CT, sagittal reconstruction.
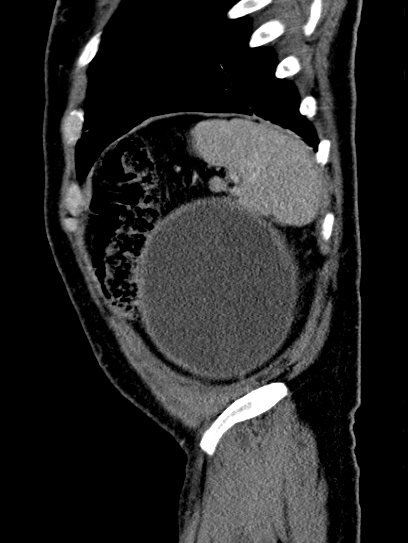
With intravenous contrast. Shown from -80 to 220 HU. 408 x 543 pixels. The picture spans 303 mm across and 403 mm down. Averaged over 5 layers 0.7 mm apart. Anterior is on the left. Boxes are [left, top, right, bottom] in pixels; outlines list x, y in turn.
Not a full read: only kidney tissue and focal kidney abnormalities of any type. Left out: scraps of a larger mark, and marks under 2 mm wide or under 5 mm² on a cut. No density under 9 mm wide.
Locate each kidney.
Left kidney tissue: outline [270, 226, 274, 226, 282, 231, 288, 242, 288, 244, 294, 252, 298, 260, 299, 268, 295, 281, 292, 278, 292, 274, 286, 256, 281, 246, 271, 232, 269, 227].
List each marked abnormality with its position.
The left kidney has a focal lesion of 135 by 115 mm, outline [201, 199, 220, 199, 228, 201, 264, 221, 282, 246, 292, 273, 294, 291, 294, 320, 286, 343, 281, 351, 262, 367, 247, 374, 239, 376, 237, 378, 203, 378, 197, 374, 191, 373, 189, 370, 169, 360, 163, 353, 158, 350, 148, 326, 142, 319, 141, 293, 137, 279, 137, 269, 139, 259, 143, 250, 157, 226, 172, 210, 184, 204]; attenuation near 10 HU, close to water in density.